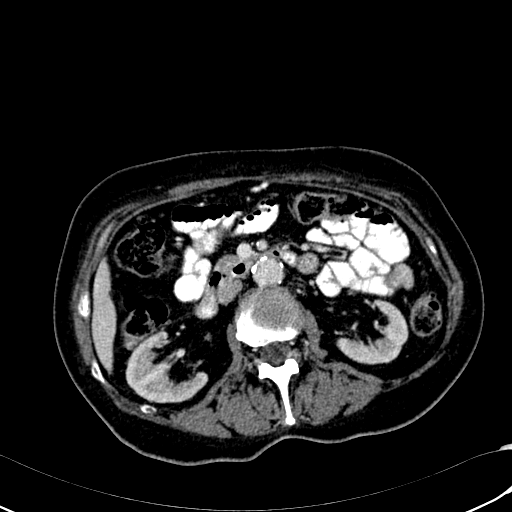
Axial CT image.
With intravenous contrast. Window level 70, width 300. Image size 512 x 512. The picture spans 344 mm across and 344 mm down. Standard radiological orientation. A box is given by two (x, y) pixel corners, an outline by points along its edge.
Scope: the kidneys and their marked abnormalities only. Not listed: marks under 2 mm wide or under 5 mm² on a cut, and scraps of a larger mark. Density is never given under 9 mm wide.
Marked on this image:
The right renal parenchyma is at (124, 330)-(209, 405); the slice crosses its middle third. Left kidney tissue: (335, 299)-(411, 366).
The right kidney shows no marked focal abnormality here.